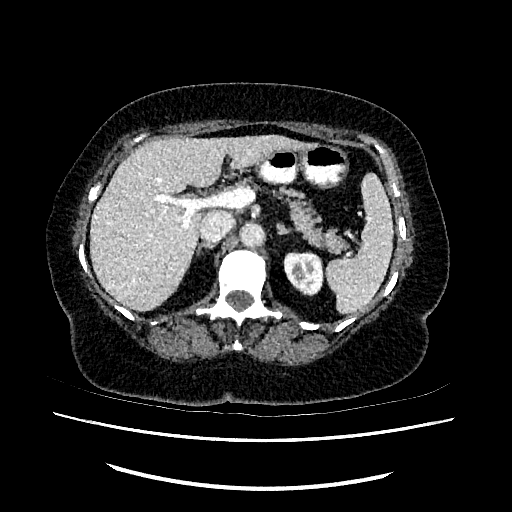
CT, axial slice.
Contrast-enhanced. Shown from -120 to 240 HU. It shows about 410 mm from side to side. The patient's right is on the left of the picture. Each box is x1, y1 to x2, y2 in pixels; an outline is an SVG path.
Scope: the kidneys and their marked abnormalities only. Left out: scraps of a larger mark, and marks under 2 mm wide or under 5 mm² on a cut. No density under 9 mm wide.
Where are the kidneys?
The right kidney is not seen on this cut. Left kidney tissue: x1=282 y1=251 x2=326 y2=297, cut through its upper third.
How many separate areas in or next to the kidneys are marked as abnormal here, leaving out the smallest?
None.
No focal lesion is recorded in the left kidney on this cut.